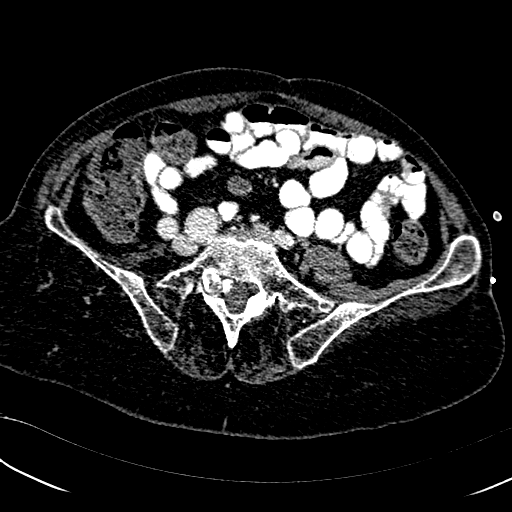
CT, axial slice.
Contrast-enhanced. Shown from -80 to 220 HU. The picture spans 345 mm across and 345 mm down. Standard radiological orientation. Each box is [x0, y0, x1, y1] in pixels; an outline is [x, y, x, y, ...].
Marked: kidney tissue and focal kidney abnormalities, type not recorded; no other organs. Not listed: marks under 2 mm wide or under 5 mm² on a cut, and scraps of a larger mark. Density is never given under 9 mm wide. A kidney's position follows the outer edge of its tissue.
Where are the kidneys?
The slice lies below the level of the kidney, by about 7 cm; no kidney tissue is cut.
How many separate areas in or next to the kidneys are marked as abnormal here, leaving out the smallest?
None.